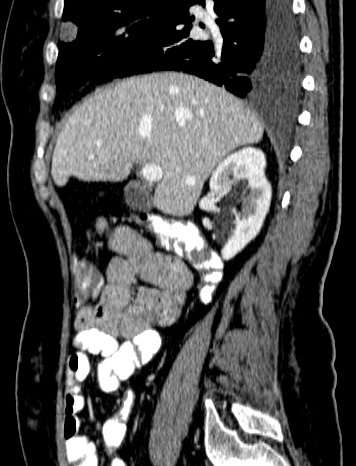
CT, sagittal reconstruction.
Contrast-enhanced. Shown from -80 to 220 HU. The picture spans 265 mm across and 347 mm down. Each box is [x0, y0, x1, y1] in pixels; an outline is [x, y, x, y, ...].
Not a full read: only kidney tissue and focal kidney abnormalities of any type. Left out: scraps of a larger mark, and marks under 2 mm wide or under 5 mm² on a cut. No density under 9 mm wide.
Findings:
Right kidney tissue: [207, 145, 273, 260].
No focal abnormality is marked in the right kidney on this image.